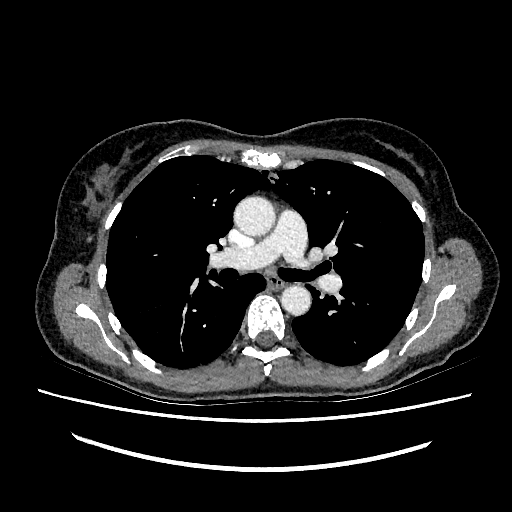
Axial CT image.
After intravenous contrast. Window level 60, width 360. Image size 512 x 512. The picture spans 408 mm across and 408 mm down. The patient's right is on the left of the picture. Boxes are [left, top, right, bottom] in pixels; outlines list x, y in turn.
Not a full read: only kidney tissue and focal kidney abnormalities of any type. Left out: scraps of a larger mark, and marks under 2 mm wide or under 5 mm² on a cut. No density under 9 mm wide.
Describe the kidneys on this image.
This slice is about 15 cm above the level of the kidneys and shows no kidney.